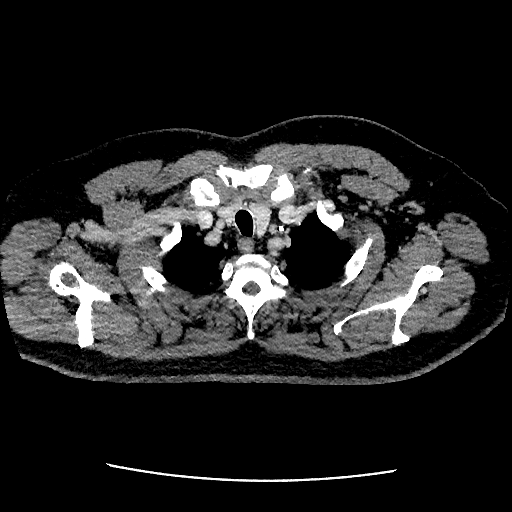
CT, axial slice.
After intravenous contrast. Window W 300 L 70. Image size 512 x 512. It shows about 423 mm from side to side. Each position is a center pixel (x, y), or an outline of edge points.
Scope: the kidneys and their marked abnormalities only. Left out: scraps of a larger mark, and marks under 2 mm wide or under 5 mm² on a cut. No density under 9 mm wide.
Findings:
This slice is about 26 cm above the level of the kidneys and shows no kidney.